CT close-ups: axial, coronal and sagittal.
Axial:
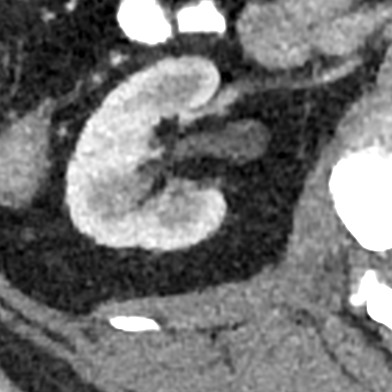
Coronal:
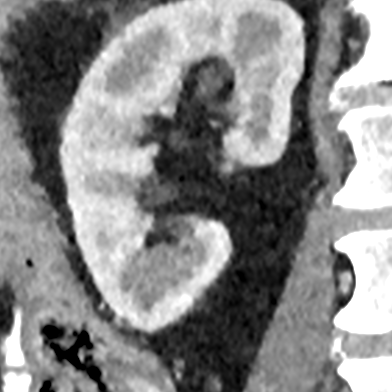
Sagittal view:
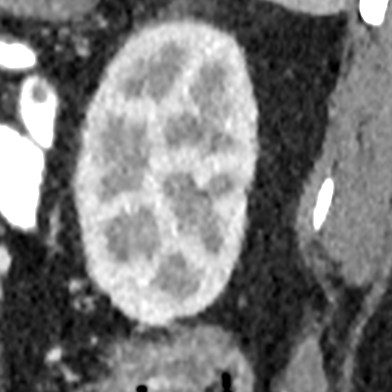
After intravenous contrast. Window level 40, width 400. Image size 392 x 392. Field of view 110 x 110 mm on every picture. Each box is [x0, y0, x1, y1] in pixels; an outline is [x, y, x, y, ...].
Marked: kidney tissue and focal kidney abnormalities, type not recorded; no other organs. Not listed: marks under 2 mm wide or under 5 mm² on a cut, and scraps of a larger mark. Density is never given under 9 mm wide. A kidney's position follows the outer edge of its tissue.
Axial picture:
Right kidney tissue: [61, 51, 231, 254]; the slice crosses its mid portion.
The right kidney shows no marked lesion here.
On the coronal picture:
Right kidney [56, 0, 309, 336].
No lesion is recorded in the right kidney on this cut.
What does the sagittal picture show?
Right kidney tissue: [71, 15, 265, 331].
The right kidney shows no marked lesion here.